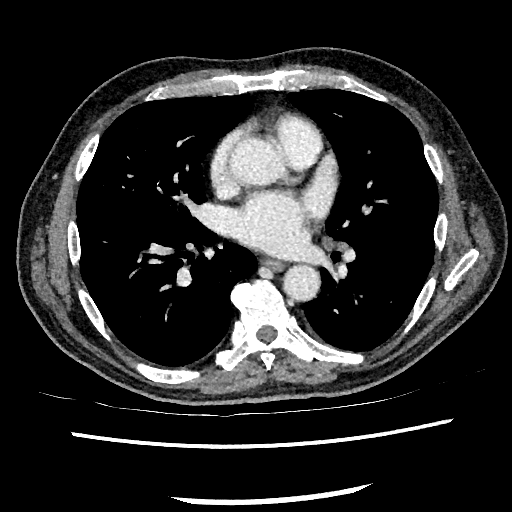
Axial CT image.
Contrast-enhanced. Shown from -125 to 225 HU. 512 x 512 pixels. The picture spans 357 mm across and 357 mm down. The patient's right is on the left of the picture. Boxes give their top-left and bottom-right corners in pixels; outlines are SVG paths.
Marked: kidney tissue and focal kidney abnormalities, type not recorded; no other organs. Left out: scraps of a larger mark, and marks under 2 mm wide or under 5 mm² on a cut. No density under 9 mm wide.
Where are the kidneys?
This slice is about 12 cm above the level of the kidneys and shows no kidney.
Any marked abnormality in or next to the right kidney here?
No.
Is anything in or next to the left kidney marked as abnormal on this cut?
No.